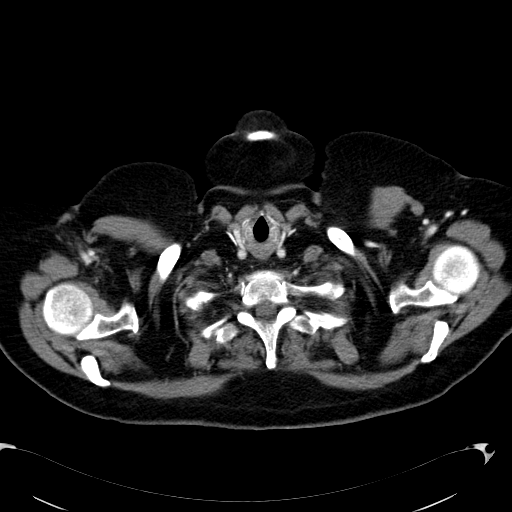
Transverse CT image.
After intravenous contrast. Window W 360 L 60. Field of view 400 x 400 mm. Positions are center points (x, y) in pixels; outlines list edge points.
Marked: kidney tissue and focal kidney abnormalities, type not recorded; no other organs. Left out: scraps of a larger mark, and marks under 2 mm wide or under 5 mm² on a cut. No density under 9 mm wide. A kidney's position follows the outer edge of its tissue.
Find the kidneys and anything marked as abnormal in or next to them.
This slice is about 25 cm above the level of the kidneys and shows no kidney.